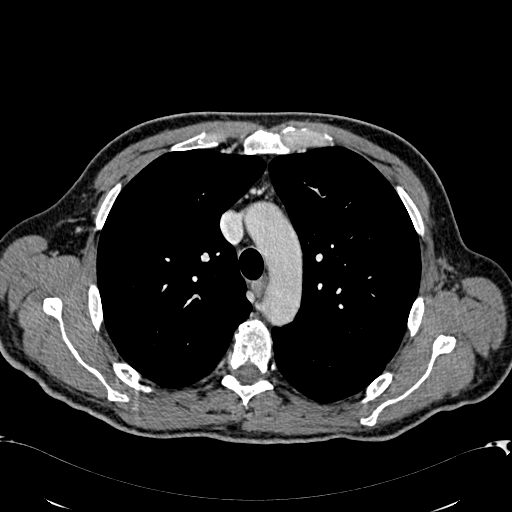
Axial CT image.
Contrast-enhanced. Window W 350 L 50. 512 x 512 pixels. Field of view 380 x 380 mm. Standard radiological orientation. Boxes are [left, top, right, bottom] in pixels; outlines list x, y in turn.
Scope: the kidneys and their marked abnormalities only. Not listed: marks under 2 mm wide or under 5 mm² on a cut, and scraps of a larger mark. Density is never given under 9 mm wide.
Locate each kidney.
The slice lies above the level of the kidneys, by about 18 cm; no kidney tissue is cut.
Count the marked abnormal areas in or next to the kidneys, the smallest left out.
None.